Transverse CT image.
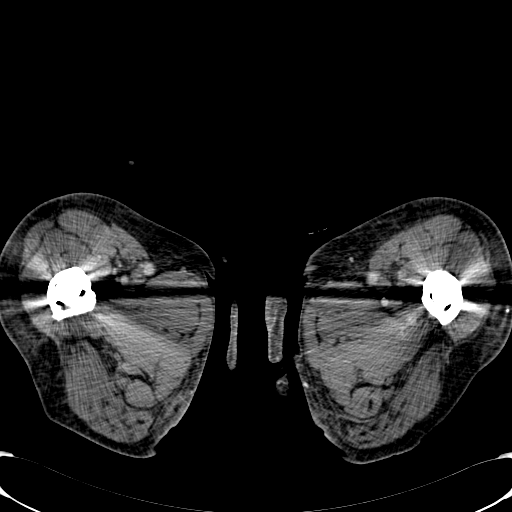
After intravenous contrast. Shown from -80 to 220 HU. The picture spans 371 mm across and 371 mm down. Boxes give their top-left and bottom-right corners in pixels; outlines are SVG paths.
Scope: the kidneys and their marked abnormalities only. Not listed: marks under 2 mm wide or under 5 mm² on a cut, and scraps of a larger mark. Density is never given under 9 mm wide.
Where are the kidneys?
No kidney is on this slice, which lies roughly 24 cm below the level of the kidneys.
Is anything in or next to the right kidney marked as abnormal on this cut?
No.
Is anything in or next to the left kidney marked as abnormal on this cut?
No.